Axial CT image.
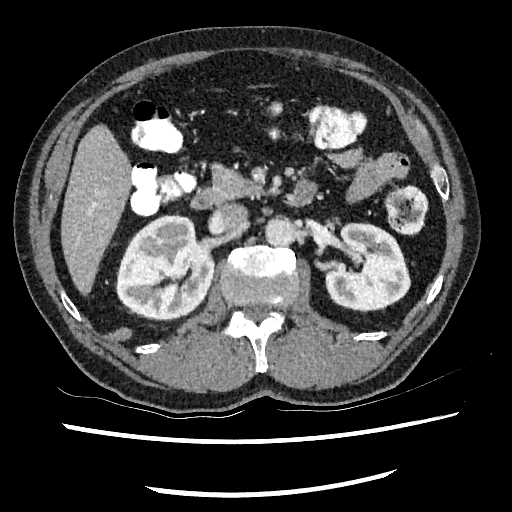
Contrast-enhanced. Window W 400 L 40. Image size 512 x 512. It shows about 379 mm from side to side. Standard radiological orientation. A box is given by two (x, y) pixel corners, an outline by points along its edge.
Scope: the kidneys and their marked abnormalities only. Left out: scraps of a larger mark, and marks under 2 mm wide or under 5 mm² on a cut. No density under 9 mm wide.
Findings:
Right kidney (115, 213)-(215, 322). Left kidney tissue: (324, 221)-(413, 313); the slice crosses its interpolar region.
No focal abnormality is marked in either kidney on this image.